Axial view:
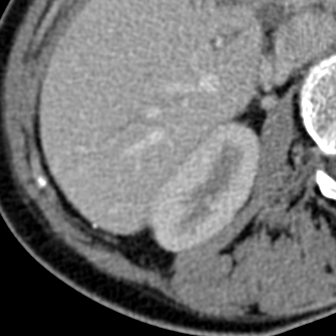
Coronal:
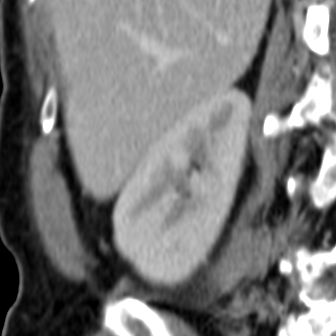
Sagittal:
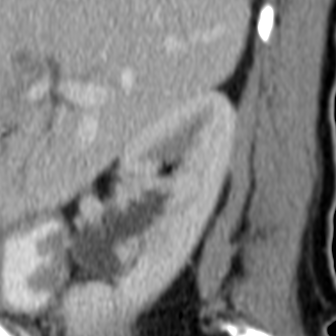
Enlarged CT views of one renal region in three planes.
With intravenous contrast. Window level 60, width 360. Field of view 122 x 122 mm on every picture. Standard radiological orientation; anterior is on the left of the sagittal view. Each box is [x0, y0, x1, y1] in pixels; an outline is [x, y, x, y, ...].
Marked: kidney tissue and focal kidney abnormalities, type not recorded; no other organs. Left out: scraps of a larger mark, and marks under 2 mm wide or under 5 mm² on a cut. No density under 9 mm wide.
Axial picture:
Right kidney tissue: outline [215, 123, 243, 123, 243, 125, 250, 131, 254, 132, 254, 136, 257, 137, 257, 142, 259, 144, 259, 162, 257, 164, 257, 181, 254, 183, 254, 188, 250, 190, 250, 194, 243, 204, 243, 208, 234, 215, 234, 220, 229, 227, 214, 238, 209, 238, 207, 242, 195, 244, 189, 249, 160, 249, 159, 244, 154, 241, 153, 222, 149, 218, 149, 212, 153, 208, 154, 195, 165, 182, 165, 178, 167, 178, 169, 174, 177, 168, 178, 163, 188, 155, 190, 148, 196, 144]; the slice crosses its upper pole.
No lesion is recorded in the right kidney on this cut.
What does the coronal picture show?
Right kidney tissue: outline [228, 87, 236, 87, 244, 92, 250, 104, 250, 123, 246, 138, 243, 164, 236, 184, 233, 201, 221, 230, 205, 261, 182, 282, 158, 282, 142, 273, 122, 255, 121, 251, 117, 247, 113, 222, 113, 214, 117, 200, 135, 167, 139, 164, 148, 149, 160, 135, 166, 132, 170, 126, 183, 116, 190, 108, 196, 107, 212, 92, 222, 91].
The right kidney shows no marked lesion here.
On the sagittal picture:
Right kidney tissue: outline [211, 90, 222, 91, 227, 96, 235, 110, 237, 131, 234, 144, 231, 147, 233, 159, 232, 164, 224, 176, 213, 213, 204, 226, 204, 230, 197, 241, 190, 260, 156, 297, 128, 320, 124, 322, 115, 322, 110, 329, 105, 330, 98, 335, 84, 335, 74, 330, 68, 329, 60, 316, 60, 307, 68, 291, 73, 286, 82, 282, 111, 282, 115, 275, 132, 260, 134, 248, 142, 241, 144, 233, 151, 227, 157, 218, 165, 201, 165, 197, 160, 192, 143, 190, 137, 186, 129, 186, 123, 181, 121, 172, 123, 142, 143, 124, 148, 123, 163, 109, 178, 100, 184, 99, 196, 91].
No focal abnormality is marked in the right kidney on this image.